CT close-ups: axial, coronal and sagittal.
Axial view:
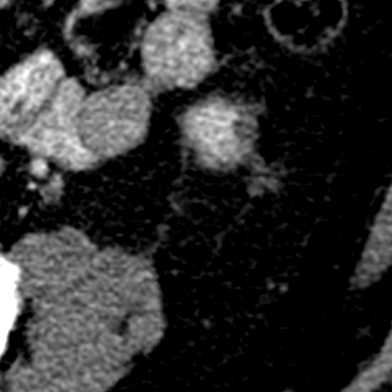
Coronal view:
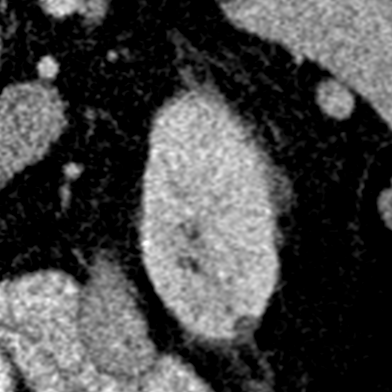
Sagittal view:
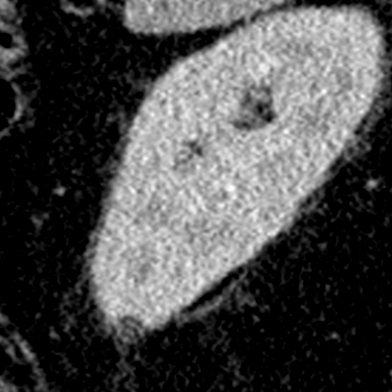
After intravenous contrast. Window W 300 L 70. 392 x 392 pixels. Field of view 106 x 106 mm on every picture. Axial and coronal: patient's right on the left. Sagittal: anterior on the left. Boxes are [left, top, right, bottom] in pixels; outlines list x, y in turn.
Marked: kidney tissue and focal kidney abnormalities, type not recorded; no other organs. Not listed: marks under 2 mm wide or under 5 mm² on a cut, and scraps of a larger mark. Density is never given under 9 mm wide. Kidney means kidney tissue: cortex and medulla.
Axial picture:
Left kidney [181, 95, 250, 167], cut through its lower pole.
6 mm focal abnormality of the left kidney, lateral part, outline [240, 121, 248, 121, 252, 123, 255, 128, 254, 138, 250, 142, 241, 142, 235, 135, 235, 126].
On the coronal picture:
Left kidney [138, 92, 282, 346].
Focal abnormality of the left kidney, lateral lower pole, 6 mm, outline [242, 316, 251, 317, 257, 324, 257, 329, 248, 337, 238, 336, 234, 330, 234, 324].
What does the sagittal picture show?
Left kidney tissue: [89, 4, 390, 333].
Focal abnormality of the left kidney, lower pole, 7 mm, outline [124, 315, 133, 316, 143, 324, 144, 330, 138, 336, 136, 337, 124, 337, 123, 336, 119, 326, 119, 318].
Axial [233, 119, 257, 144], coronal [232, 314, 259, 339] and sagittal [117, 313, 146, 339] show the same focal abnormality: left kidney, lower pole, 6 x 7 x 6 mm (transverse x AP x craniocaudal).